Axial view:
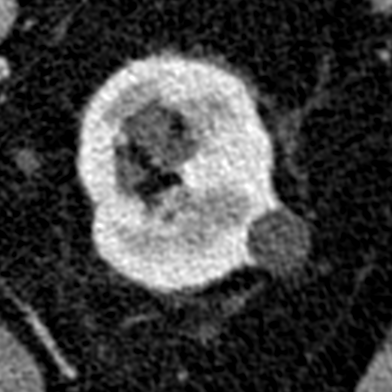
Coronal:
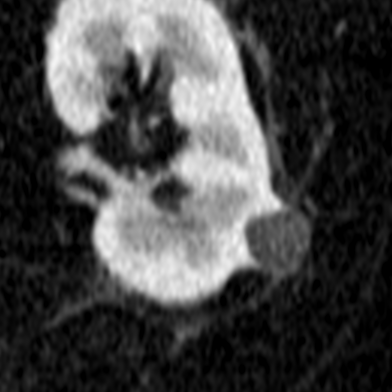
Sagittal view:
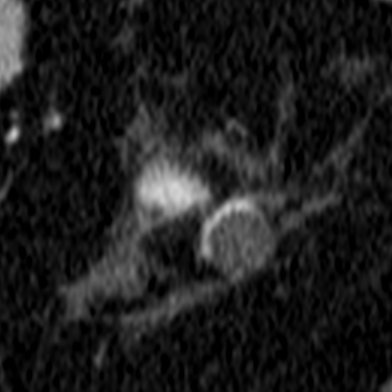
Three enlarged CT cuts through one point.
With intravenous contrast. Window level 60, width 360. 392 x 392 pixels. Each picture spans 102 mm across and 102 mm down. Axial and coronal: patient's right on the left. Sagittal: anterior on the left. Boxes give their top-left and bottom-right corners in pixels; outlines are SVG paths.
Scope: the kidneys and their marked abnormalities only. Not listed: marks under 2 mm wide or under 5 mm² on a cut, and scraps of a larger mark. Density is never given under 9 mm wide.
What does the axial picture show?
Left kidney tissue: outline M147 58H193L196 61L214 64L232 73L233 77L241 82L254 98L260 119L269 128V134L272 137V182L278 191V203L283 211L274 212L262 218L248 235V246L258 259L257 264L247 263L241 269L223 278H217L211 284H202L187 290H156L146 284H141L134 278H129L122 272H117L109 261L101 256L94 233V198L91 192L83 187L76 164V156L79 153V126L82 123L83 113L87 117L88 116L89 106L98 89L105 85L114 73L122 70L132 61H143Z.
16 mm lesion of the left kidney, posterolateral part, at x1=246 y1=210 x2=310 y2=274; attenuation near 0 HU, near water density.
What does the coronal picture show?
Left kidney tissue: outline M62 0H210L229 20L237 52L242 57L248 96L257 114L261 134L269 149L270 180L273 190L280 199V204L267 215L256 217L245 226L249 248L259 267L238 269L213 293L194 300L152 298L135 288L124 285L108 272L94 237L97 208L101 200L110 190L113 180L131 182L139 188L147 190L156 201L162 204L170 205L182 199L187 189L179 173L184 157L187 134L173 111L171 92L173 80L170 69L156 57L147 62H140L131 55L125 56L117 66L111 67L107 72L104 83L107 108L105 122L88 136L75 135L69 130L54 108L49 81L45 75V57L49 51V37Z.
18 mm lesion of the left kidney, lateral part, at x1=242 y1=203 x2=315 y2=277.
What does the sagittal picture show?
Left kidney x1=135 y1=167 x2=207 y2=221.
Lesion of the left kidney, 18 mm, at x1=208 y1=203 x2=274 y2=277.
The lesion at x1=246 y1=210 x2=310 y2=274 (axial), x1=242 y1=203 x2=315 y2=277 (coronal) and x1=208 y1=203 x2=274 y2=277 (sagittal) is one and the same: left kidney, posterolateral part, at the junction of the lower pole and mid portion, transverse 18 mm, AP 16 mm, craniocaudal 18 mm.